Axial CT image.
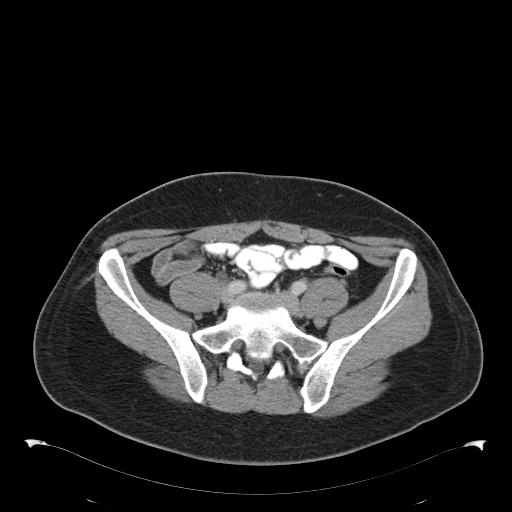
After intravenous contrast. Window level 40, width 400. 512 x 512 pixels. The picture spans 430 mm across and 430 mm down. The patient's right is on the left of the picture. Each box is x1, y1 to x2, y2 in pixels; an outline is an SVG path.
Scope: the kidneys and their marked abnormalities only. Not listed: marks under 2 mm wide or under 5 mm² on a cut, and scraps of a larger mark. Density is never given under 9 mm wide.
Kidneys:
This slice is about 9 cm below the level of the kidneys and shows no kidney.